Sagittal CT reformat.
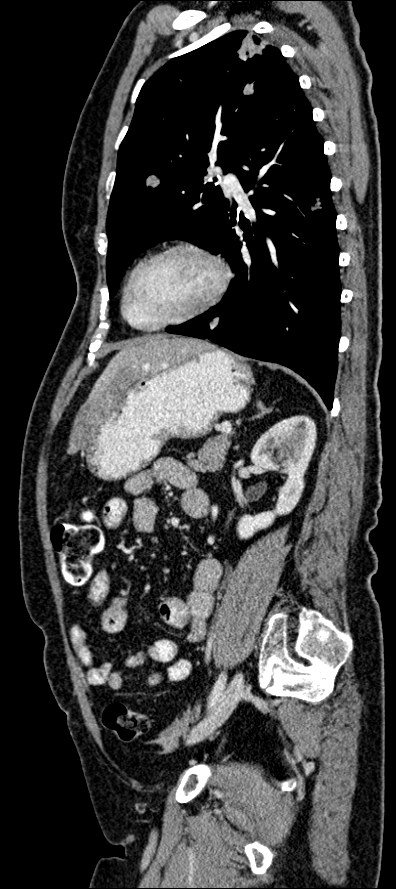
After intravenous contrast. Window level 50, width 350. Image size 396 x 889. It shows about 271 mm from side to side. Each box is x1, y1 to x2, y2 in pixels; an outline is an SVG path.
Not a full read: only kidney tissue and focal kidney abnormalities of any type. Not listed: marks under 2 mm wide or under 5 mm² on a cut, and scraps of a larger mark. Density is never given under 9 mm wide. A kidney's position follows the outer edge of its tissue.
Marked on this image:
Left kidney tissue: x1=236 y1=413 x2=318 y2=538.
No abnormality is recorded in the left kidney on this cut.